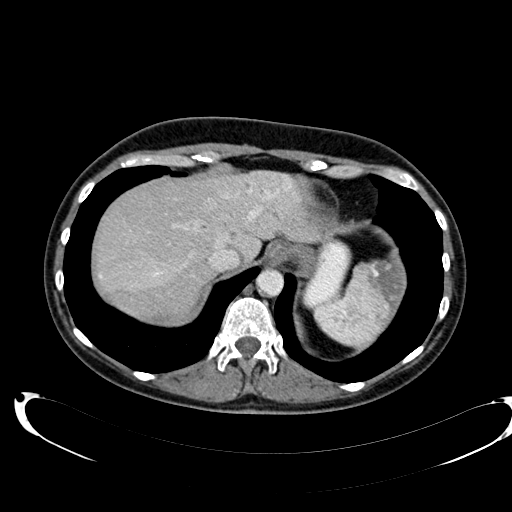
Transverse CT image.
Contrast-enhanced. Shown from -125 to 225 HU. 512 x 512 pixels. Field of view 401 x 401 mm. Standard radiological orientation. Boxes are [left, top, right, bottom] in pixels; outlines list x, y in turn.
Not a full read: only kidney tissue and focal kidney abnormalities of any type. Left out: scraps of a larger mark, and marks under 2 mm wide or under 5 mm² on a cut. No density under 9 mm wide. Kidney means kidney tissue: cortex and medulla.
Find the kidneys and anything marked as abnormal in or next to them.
No kidney is on this slice, which lies about 3 cm above the level of the kidneys.